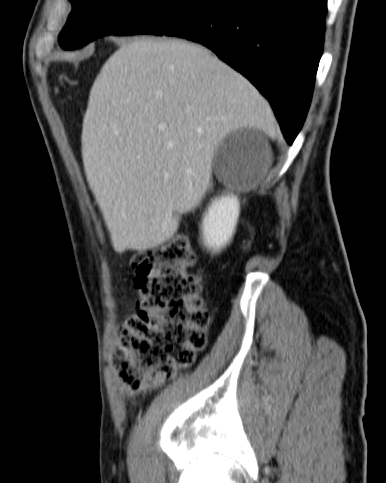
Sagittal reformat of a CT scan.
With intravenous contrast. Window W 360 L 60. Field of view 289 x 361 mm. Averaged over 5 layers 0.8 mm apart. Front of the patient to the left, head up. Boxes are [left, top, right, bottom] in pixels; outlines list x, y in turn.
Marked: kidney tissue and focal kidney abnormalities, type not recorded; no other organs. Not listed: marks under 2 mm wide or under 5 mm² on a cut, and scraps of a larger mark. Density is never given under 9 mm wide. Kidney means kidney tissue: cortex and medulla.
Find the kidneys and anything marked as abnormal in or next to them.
Right kidney [200, 192, 241, 252].
50 by 42 mm focal lesion of the right kidney, upper third, outline [244, 127, 257, 128, 268, 134, 268, 143, 272, 157, 268, 172, 262, 182, 254, 190, 238, 192, 225, 186, 212, 172, 211, 169, 214, 153, 225, 136, 230, 132]; attenuation near 30 HU, hypodense to the adjacent parenchyma (105 HU).